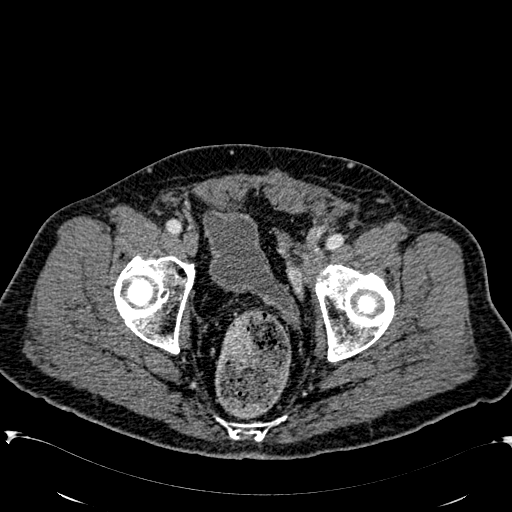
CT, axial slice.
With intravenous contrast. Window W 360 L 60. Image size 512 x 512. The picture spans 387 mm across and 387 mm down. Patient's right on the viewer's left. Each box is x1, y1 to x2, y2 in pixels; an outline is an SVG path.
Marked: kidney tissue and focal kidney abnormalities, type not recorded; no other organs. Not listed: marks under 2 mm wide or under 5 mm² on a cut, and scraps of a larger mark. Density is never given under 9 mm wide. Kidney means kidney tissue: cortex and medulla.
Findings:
This slice is about 16 cm below the level of the kidneys and shows no kidney.